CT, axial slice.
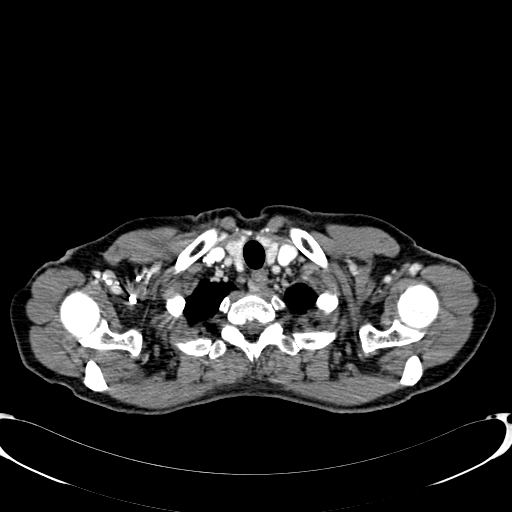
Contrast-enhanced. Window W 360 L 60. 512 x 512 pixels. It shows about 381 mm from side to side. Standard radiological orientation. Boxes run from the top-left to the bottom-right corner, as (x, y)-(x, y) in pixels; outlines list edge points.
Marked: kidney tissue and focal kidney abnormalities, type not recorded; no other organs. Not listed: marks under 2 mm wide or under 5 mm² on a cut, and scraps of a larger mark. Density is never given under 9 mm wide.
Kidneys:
No kidney is on this slice, which lies roughly 27 cm above the level of the kidneys.